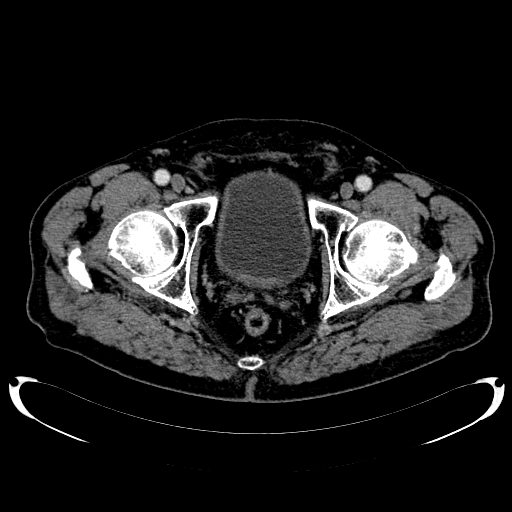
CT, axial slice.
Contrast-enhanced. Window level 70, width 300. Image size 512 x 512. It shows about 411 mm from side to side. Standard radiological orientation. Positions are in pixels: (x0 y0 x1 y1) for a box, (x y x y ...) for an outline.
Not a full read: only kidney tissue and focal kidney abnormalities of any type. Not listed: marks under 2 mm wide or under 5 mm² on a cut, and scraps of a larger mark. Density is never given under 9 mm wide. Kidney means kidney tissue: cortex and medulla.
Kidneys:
The slice lies below the level of the kidneys, by about 15 cm; no kidney tissue is cut.